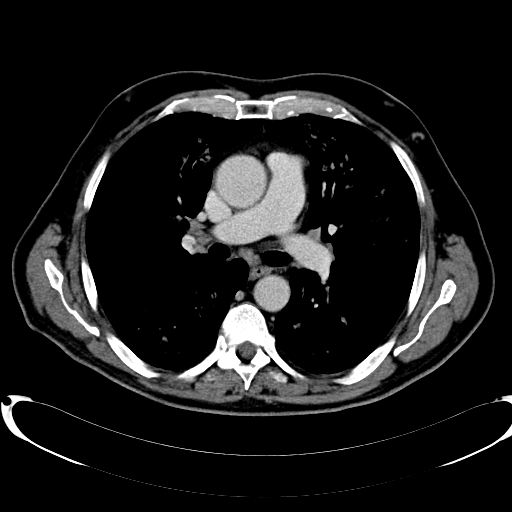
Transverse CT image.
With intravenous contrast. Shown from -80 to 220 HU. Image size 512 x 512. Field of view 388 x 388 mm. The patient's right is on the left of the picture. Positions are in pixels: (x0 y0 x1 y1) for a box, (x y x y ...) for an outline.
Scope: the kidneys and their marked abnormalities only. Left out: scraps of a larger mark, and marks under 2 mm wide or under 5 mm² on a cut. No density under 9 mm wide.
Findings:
This slice is about 18 cm above the level of the kidneys and shows no kidney.